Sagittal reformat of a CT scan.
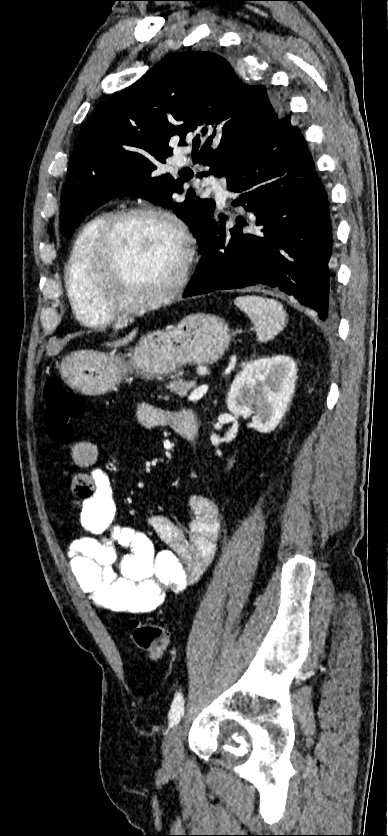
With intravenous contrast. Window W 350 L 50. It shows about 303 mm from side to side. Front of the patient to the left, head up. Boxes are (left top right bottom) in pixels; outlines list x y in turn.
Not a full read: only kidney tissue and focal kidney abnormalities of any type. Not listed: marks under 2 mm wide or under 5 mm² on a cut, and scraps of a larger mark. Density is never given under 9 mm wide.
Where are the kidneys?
Left kidney tissue: outline (276 354 288 355 294 360 294 362 297 365 297 380 295 382 292 399 280 424 274 430 268 433 261 433 252 429 249 424 252 420 249 416 245 418 232 414 227 408 226 399 228 396 230 386 248 361 262 357 269 357).
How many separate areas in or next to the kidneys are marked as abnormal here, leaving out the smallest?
None.
The left kidney shows no marked lesion here.